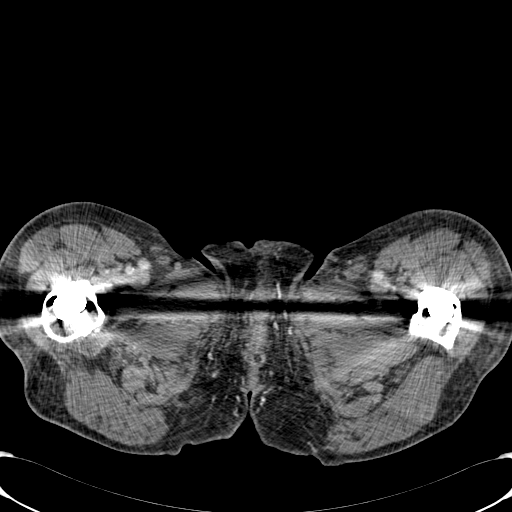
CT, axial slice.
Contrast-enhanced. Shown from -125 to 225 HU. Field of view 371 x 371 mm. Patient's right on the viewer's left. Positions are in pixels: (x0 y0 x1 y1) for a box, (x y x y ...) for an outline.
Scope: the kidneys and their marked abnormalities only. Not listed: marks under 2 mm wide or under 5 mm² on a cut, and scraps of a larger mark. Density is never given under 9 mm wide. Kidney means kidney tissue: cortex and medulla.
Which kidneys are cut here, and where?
The slice lies below the level of the kidneys, by roughly 22 cm; no kidney tissue is cut.
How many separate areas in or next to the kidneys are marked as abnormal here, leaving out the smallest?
None.